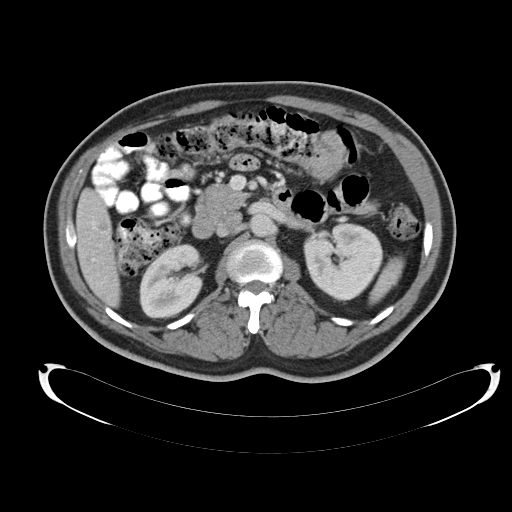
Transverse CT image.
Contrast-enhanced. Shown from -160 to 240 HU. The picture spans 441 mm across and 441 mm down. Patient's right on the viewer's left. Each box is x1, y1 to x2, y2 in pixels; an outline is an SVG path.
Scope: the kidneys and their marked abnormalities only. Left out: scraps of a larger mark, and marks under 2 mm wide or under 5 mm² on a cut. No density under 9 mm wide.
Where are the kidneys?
Right kidney tissue: x1=138 y1=243 x2=204 y2=320; the slice crosses its middle third. Left kidney x1=302 y1=222 x2=385 y2=303.
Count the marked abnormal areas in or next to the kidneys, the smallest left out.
None to list on this cut.
The right kidney shows no marked focal lesion here.